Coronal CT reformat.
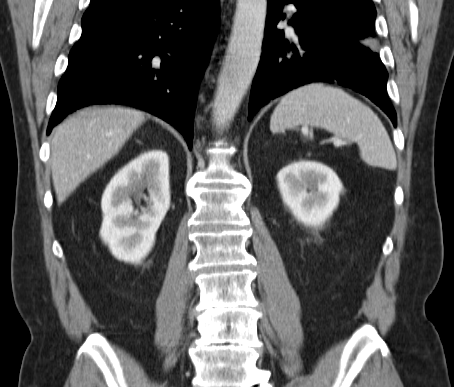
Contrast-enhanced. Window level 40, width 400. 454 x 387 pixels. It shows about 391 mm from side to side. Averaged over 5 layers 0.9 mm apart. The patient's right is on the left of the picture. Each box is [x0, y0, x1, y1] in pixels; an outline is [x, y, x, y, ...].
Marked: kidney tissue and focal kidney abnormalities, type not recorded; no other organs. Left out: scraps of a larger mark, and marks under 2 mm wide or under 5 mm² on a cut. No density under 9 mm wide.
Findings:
Right kidney tissue: outline [153, 150, 162, 150, 166, 152, 168, 155, 170, 205, 165, 217, 155, 233, 154, 243, 150, 252, 141, 263, 127, 263, 116, 258, 107, 244, 102, 239, 101, 229, 104, 216, 102, 211, 102, 197, 104, 190, 110, 180, 120, 169, 139, 155]. Left kidney tissue: outline [300, 159, 322, 162, 327, 165, 333, 169, 339, 177, 342, 184, 342, 191, 337, 207, 325, 224, 320, 227, 311, 227, 309, 225, 304, 225, 301, 222, 299, 222, 284, 203, 282, 195, 278, 188, 277, 174, 284, 166].
No focal abnormality is marked in either kidney on this image.